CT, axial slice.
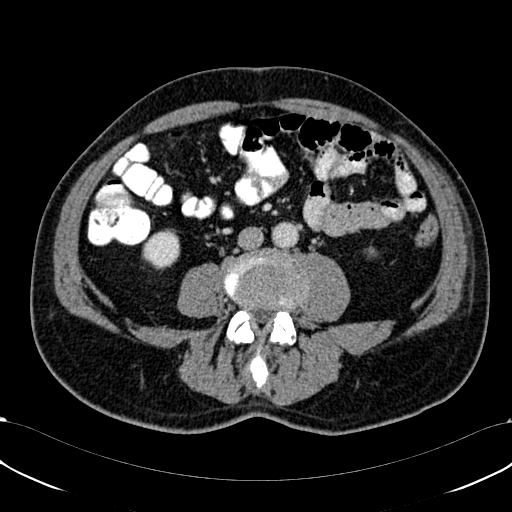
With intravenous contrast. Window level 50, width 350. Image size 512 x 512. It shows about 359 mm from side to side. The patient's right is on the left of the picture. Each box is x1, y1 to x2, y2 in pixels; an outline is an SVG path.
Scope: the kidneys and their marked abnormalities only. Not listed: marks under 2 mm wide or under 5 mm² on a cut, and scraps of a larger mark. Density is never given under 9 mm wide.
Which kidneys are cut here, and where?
The right renal parenchyma is at x1=141 y1=228 x2=183 y2=272; the slice crosses its lower pole. The left renal parenchyma is at x1=362 y1=243 x2=381 y2=260.
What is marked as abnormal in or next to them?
No focal abnormality is marked in either kidney on this image.